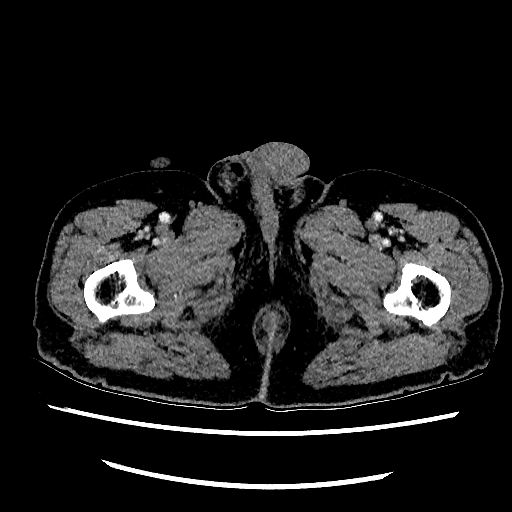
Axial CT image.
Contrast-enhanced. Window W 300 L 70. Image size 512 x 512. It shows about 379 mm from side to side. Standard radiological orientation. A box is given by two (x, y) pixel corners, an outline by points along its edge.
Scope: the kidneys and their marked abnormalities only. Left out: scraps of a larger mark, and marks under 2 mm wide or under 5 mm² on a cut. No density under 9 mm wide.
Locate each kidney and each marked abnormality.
The slice lies below the level of the kidneys, by roughly 25 cm; no kidney tissue is cut.